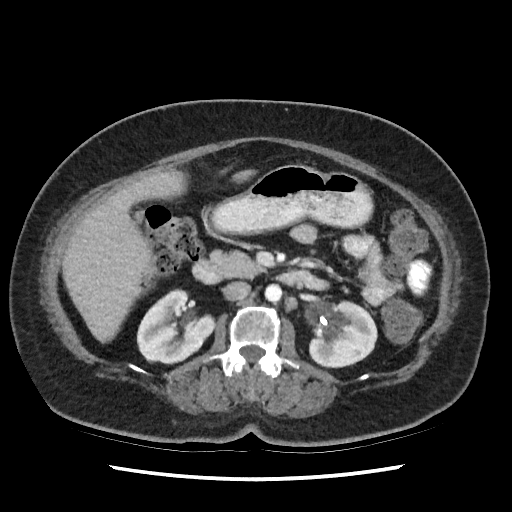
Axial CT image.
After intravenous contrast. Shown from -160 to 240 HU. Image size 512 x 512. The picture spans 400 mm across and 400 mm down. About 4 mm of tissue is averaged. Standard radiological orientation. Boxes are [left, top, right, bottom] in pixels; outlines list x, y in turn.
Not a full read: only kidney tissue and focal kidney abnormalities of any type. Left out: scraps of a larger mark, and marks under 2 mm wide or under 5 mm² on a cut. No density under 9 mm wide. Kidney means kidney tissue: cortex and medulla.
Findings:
Right kidney tissue: outline [174, 291, 182, 291, 187, 294, 187, 302, 184, 307, 184, 311, 181, 312, 180, 315, 175, 314, 172, 318, 172, 321, 170, 322, 173, 324, 177, 324, 175, 326, 177, 334, 174, 338, 176, 340, 182, 339, 188, 327, 200, 317, 206, 315, 214, 317, 215, 328, 209, 337, 204, 341, 200, 349, 193, 355, 189, 356, 186, 360, 175, 362, 172, 364, 164, 364, 162, 362, 148, 362, 143, 357, 138, 346, 138, 329, 143, 317, 150, 310, 150, 308, 153, 307, 161, 298, 167, 296, 169, 293], at the level of its middle third. Left kidney tissue: outline [344, 301, 355, 303, 356, 305, 365, 308, 369, 312, 372, 319, 374, 320, 376, 331, 378, 332, 378, 338, 376, 339, 375, 347, 369, 356, 366, 357, 364, 360, 357, 362, 356, 364, 343, 367, 321, 366, 317, 364, 312, 358, 310, 352, 310, 344, 312, 340, 316, 338, 324, 338, 327, 340, 337, 339, 341, 338, 343, 335, 346, 334, 347, 320, 338, 308, 339, 303]; the slice crosses its middle third.
No focal abnormality is marked in either kidney on this image.